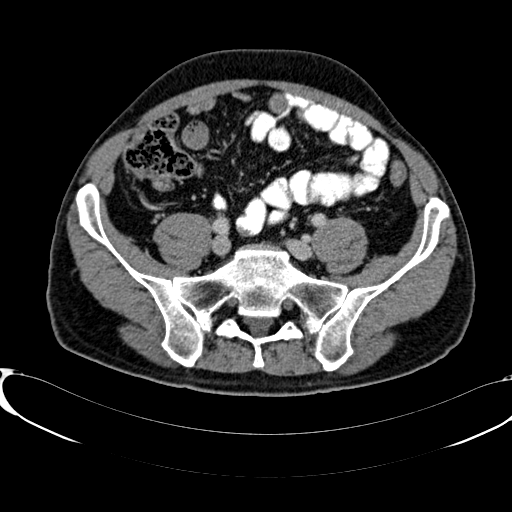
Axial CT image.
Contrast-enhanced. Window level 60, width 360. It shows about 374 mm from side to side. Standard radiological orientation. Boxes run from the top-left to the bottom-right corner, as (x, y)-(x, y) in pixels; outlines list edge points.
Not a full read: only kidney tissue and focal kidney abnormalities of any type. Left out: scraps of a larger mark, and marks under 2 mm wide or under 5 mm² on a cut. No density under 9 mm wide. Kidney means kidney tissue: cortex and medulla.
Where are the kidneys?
No kidney is on this slice, which lies about 8 cm below the level of the kidneys.
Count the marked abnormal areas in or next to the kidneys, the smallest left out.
None.